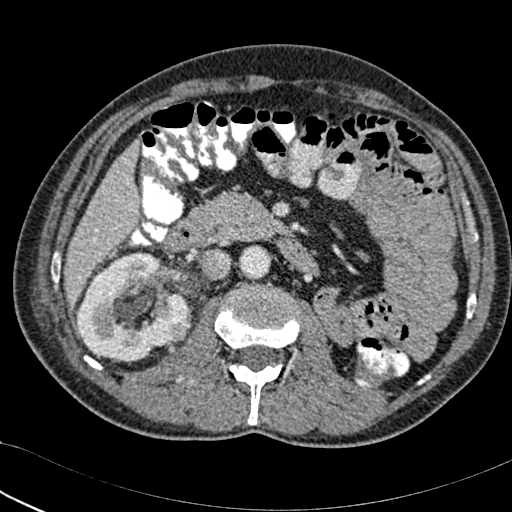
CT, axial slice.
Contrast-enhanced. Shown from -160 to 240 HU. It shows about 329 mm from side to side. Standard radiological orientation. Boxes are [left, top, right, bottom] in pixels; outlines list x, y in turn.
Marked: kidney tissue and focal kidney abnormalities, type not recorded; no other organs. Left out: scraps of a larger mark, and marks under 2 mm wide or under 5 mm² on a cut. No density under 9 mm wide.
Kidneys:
Right kidney tissue: outline [133, 253, 151, 254, 159, 263, 156, 265, 155, 272, 136, 293, 132, 296, 122, 296, 120, 299, 119, 294, 119, 297, 114, 298, 109, 304, 108, 305, 114, 316, 119, 321, 119, 325, 125, 328, 141, 329, 151, 324, 155, 320, 155, 318, 166, 318, 168, 316, 169, 311, 163, 299, 165, 298, 165, 296, 169, 295, 177, 295, 185, 302, 187, 301, 187, 305, 189, 306, 189, 326, 187, 331, 183, 329, 181, 325, 177, 325, 171, 330, 170, 334, 173, 339, 178, 340, 177, 343, 161, 347, 151, 347, 149, 355, 141, 360, 119, 361, 110, 357, 97, 354, 87, 347, 81, 339, 81, 336, 77, 329, 77, 313, 78, 310, 80, 310, 82, 301, 89, 294, 96, 277, 105, 273, 111, 265, 121, 260, 122, 257]. There is no left kidney.
Focal abnormality of the right kidney, at [151, 297, 170, 319]; only its edge is cut here. Right renal focal abnormality, at [169, 324, 187, 341]; only its edge is cut here.
Impression: two marked focal abnormalities on this image.